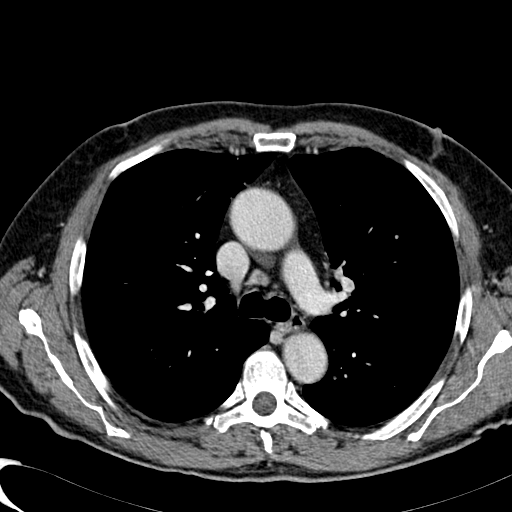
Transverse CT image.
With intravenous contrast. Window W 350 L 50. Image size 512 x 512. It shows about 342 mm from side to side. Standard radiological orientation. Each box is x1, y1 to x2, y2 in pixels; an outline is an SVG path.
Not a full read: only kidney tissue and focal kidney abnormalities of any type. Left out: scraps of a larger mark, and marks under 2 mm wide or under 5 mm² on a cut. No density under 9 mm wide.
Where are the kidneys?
This slice is about 17 cm above the level of the kidneys and shows no kidney.
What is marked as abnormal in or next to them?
None.